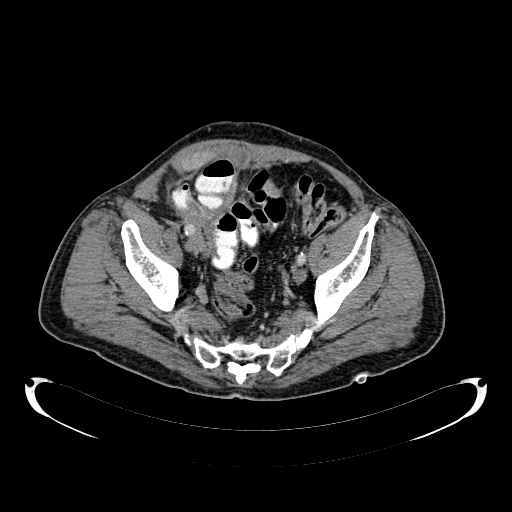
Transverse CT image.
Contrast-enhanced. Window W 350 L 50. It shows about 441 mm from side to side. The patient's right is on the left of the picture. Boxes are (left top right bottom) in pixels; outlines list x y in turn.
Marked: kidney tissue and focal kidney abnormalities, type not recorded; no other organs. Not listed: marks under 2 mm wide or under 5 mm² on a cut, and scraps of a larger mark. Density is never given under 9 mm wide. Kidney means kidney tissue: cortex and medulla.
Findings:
No kidney is on this slice, which lies roughly 7 cm below the level of the kidneys.